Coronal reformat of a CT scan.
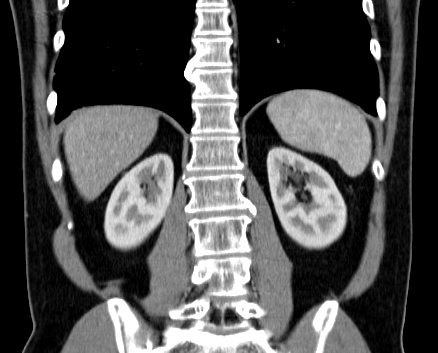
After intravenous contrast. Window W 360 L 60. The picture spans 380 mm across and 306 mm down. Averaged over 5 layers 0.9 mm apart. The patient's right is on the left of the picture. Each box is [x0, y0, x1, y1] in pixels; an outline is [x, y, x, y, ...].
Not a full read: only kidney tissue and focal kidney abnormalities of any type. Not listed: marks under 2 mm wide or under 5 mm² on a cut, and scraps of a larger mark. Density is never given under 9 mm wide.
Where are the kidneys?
Right kidney tissue: outline [155, 154, 167, 154, 171, 156, 174, 164, 172, 199, 169, 208, 159, 225, 140, 245, 136, 247, 131, 247, 129, 249, 119, 249, 113, 247, 109, 243, 104, 229, 106, 207, 112, 191, 119, 180, 130, 169, 144, 159]. Left kidney tissue: outline [275, 147, 290, 149, 306, 157, 319, 166, 321, 166, 329, 173, 334, 180, 346, 206, 347, 222, 344, 231, 339, 236, 339, 238, 330, 245, 319, 249, 305, 247, 294, 241, 283, 228, 271, 197, 267, 169, 268, 153, 271, 149].
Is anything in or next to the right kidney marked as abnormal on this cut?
No. No focal abnormality is recorded in the right kidney on this cut.
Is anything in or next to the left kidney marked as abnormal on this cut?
No. The left kidney shows no marked focal abnormality here.